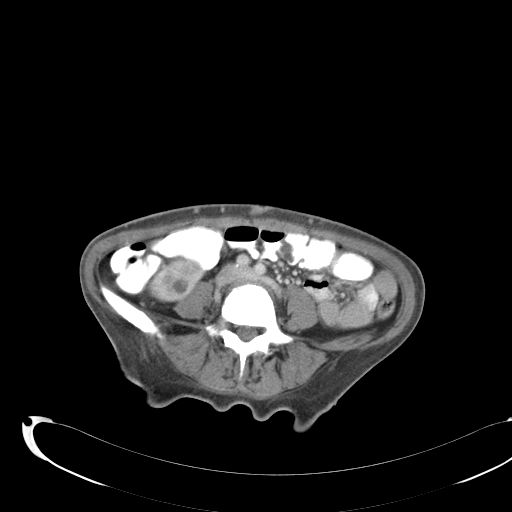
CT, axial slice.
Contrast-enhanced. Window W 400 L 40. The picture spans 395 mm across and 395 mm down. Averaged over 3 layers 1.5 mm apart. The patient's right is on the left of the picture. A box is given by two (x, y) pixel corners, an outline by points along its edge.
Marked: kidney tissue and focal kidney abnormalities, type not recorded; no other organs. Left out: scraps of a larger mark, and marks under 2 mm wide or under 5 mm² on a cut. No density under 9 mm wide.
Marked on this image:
Right kidney tissue: outline (173, 263) (191, 263) (199, 266) (201, 268) (201, 276) (199, 280) (188, 294) (179, 299) (169, 301) (155, 297) (151, 292) (151, 284) (154, 279) (166, 267); the slice crosses its lower third. The left kidney is not seen on this cut.
Focal lesion of the right kidney, 10 by 9 mm, at (173, 279)-(188, 293); average density 20 HU, close to water in density.